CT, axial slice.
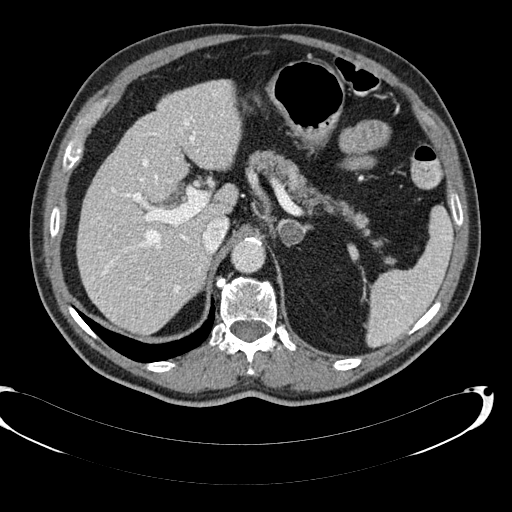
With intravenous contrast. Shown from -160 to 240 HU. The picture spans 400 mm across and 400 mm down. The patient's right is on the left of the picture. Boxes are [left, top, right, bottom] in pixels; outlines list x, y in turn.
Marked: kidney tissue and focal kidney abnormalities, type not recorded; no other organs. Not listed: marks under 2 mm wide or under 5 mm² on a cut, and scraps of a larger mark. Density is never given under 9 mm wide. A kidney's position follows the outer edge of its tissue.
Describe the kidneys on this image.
This slice is less than 3 cm above the level of the kidney and shows no kidney.